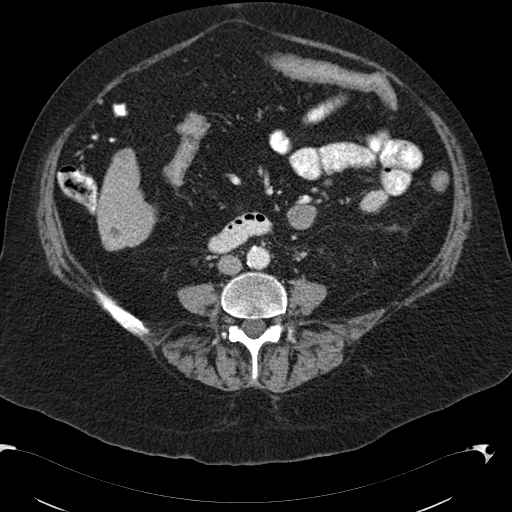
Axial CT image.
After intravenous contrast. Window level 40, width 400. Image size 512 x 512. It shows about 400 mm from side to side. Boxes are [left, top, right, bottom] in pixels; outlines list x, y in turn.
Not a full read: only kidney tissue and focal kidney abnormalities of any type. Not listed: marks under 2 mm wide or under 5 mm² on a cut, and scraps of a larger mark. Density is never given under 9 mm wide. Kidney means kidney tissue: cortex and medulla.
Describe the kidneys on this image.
No kidney is on this slice, which lies less than 3 cm below the level of the kidneys.